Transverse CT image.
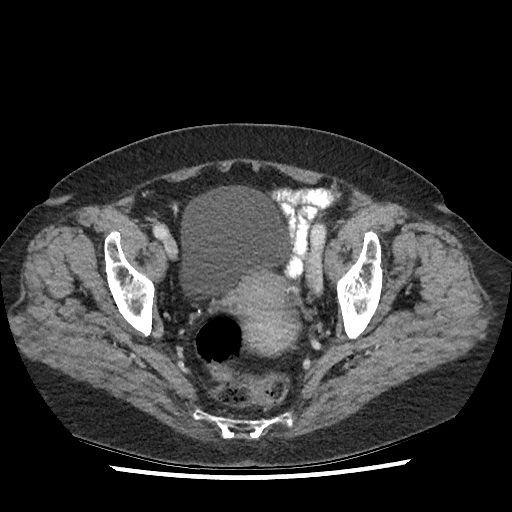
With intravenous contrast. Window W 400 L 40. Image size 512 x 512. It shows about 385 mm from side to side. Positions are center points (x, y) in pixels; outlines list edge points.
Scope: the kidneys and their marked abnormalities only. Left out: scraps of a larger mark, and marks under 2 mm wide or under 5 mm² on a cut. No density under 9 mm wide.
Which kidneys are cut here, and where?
No kidney is on this slice, which lies about 14 cm below the level of the kidneys.
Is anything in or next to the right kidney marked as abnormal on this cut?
No.
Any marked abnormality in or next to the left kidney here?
No.